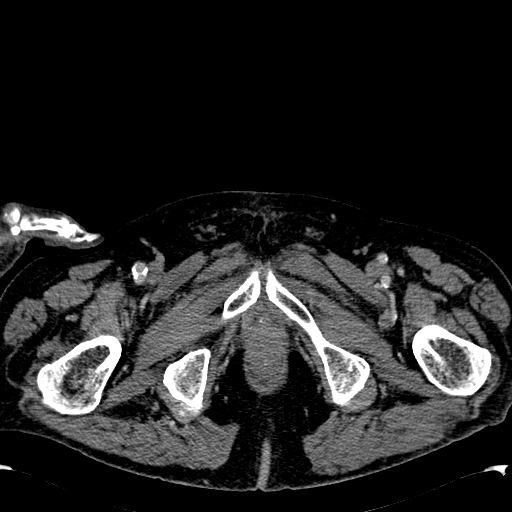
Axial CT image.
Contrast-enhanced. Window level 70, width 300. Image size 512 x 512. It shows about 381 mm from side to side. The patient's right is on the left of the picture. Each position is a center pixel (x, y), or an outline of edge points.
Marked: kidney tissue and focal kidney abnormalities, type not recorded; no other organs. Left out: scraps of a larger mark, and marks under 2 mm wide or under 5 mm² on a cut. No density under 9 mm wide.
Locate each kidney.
No kidney is on this slice, which lies about 23 cm below the level of the kidneys.
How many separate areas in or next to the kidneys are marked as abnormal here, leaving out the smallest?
None.